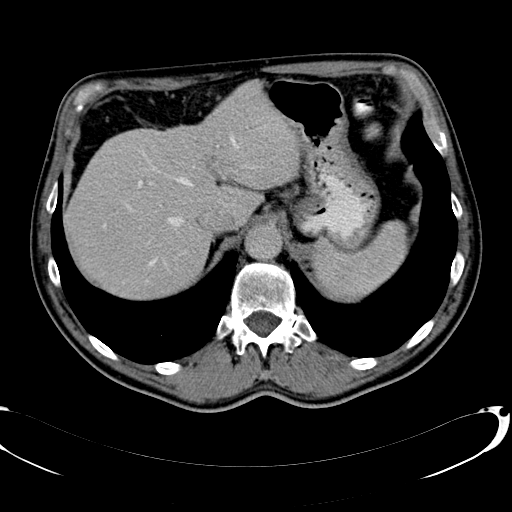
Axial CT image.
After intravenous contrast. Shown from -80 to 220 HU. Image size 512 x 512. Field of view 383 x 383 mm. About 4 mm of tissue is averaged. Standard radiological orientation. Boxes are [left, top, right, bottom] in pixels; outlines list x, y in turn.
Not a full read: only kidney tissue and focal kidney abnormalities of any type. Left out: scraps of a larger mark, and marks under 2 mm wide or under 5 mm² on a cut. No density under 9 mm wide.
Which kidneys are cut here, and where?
The slice lies above the level of the kidneys, by less than 3 cm; no kidney tissue is cut.
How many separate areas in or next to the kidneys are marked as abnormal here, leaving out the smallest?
None.